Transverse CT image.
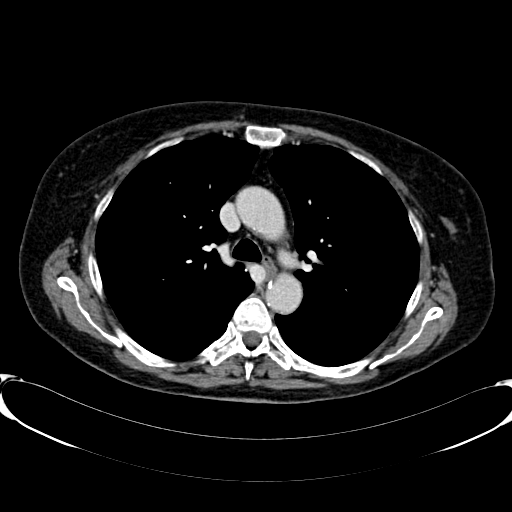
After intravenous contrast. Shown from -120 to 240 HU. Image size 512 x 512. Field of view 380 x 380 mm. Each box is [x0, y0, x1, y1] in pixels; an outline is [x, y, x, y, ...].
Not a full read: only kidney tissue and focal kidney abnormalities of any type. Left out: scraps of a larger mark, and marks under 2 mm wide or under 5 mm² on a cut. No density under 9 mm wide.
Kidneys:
The slice lies above the level of the kidney, by about 21 cm; no kidney tissue is cut.